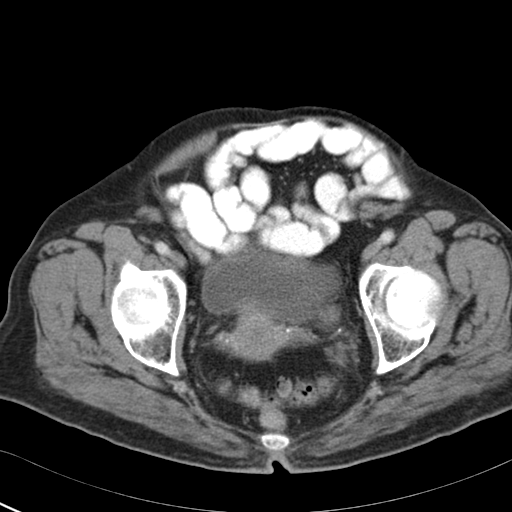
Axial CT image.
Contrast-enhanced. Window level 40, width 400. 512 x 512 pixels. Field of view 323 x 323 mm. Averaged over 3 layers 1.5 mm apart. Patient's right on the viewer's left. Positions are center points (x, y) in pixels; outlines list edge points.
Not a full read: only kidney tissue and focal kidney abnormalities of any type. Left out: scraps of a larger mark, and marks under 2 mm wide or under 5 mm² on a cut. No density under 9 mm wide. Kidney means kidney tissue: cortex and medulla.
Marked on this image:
This slice is roughly 14 cm below the level of the kidneys and shows no kidney.